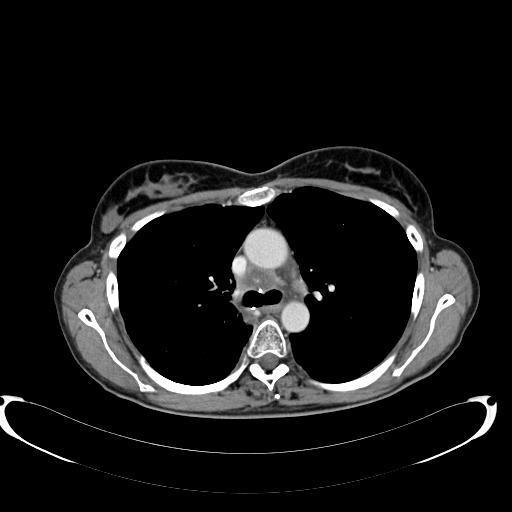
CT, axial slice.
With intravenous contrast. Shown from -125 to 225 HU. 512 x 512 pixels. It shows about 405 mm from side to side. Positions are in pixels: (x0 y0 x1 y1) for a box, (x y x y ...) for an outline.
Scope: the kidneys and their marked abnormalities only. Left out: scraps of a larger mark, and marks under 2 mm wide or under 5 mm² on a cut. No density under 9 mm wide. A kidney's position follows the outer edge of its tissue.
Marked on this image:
The slice lies above the level of the kidney, by about 18 cm; no kidney tissue is cut.